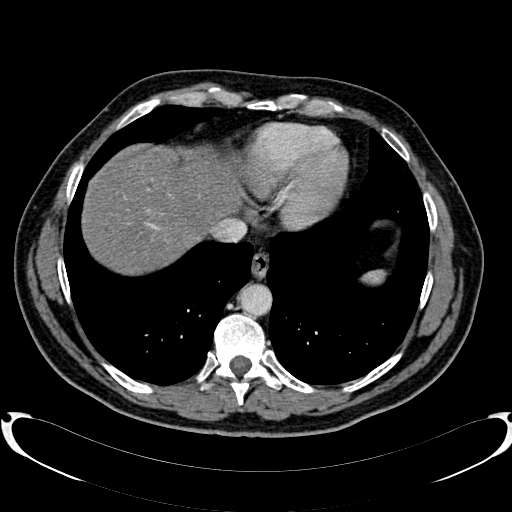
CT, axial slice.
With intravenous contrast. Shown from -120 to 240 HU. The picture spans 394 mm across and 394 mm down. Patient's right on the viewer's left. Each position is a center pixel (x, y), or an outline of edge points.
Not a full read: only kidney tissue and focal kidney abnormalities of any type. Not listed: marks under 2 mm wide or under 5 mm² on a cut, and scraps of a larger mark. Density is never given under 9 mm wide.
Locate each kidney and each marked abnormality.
No kidney is on this slice, which lies roughly 6 cm above the level of the kidneys.